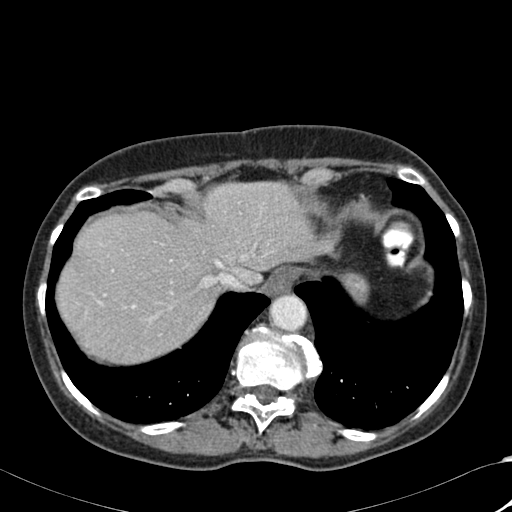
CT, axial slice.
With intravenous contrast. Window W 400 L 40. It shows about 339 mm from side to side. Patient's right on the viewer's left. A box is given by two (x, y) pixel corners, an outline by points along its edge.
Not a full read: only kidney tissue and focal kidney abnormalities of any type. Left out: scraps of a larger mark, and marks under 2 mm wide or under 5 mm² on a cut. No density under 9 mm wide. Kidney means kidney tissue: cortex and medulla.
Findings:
This slice is roughly 3 cm above the level of the kidney and shows no kidney.